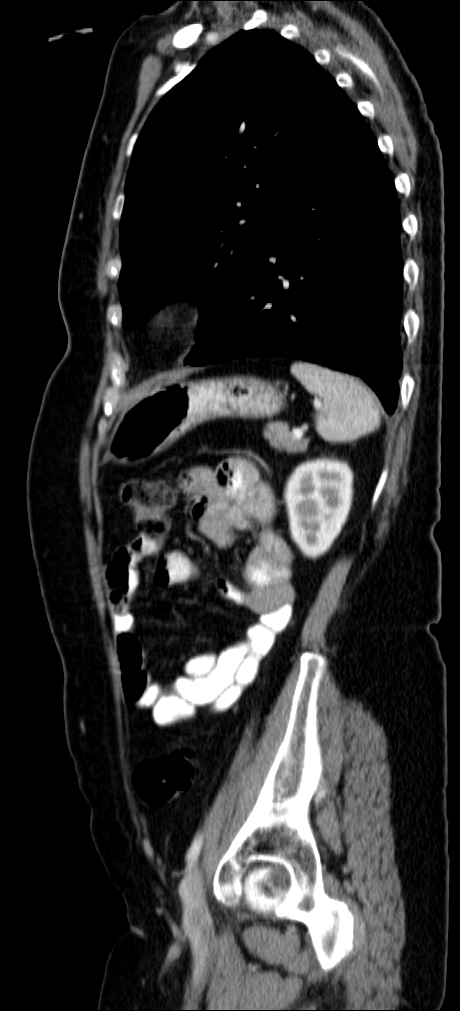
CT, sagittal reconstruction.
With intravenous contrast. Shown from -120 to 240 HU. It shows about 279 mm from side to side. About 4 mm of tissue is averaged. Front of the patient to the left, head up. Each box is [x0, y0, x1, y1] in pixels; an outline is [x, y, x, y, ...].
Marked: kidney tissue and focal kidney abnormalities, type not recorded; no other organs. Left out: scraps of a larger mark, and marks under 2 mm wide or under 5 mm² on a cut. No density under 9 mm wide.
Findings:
Left kidney tissue: [283, 457, 355, 559].
The left kidney shows no marked abnormality here.